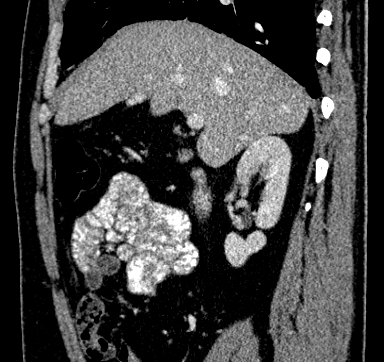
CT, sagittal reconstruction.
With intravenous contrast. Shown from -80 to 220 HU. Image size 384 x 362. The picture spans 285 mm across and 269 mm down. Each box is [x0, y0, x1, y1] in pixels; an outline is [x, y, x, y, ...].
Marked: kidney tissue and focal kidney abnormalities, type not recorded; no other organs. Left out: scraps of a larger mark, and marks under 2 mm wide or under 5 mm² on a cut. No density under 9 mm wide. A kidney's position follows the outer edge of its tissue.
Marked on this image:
Right kidney tissue: outline [269, 137, 276, 137, 281, 140, 286, 145, 287, 151, 290, 152, 290, 155, 292, 157, 282, 208, 276, 224, 271, 229, 267, 229, 264, 231, 266, 241, 263, 247, 259, 251, 251, 254, 243, 264, 234, 266, 229, 262, 227, 254, 224, 251, 224, 245, 229, 235, 232, 233, 235, 233, 242, 240, 245, 241, 249, 235, 255, 229, 258, 228, 256, 227, 256, 213, 260, 206, 263, 192, 266, 186, 264, 177, 260, 175, 258, 172, 252, 173, 250, 175, 250, 178, 246, 182, 238, 183, 236, 180, 237, 164, 245, 150, 251, 144].
The right kidney shows no marked focal abnormality here.